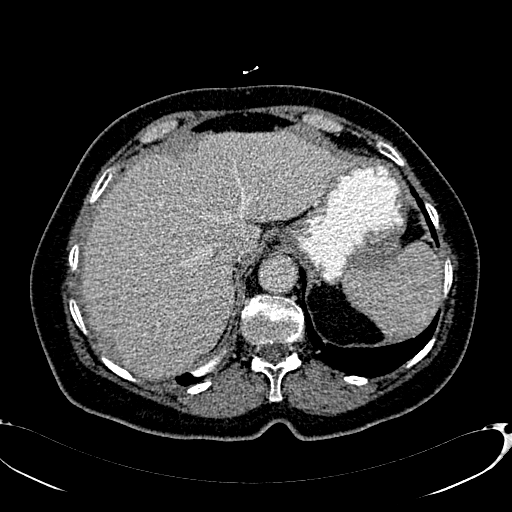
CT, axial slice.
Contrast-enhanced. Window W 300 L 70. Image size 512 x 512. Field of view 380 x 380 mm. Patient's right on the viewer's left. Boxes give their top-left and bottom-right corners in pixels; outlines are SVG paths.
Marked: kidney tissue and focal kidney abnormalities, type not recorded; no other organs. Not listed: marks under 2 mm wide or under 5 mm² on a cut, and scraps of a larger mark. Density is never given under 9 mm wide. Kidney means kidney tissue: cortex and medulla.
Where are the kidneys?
This slice is about 3 cm above the level of the kidneys and shows no kidney.
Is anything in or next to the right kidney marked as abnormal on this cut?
No.
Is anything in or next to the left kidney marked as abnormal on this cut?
No.